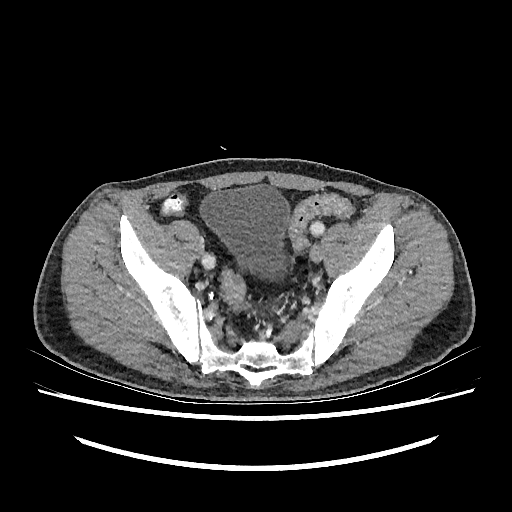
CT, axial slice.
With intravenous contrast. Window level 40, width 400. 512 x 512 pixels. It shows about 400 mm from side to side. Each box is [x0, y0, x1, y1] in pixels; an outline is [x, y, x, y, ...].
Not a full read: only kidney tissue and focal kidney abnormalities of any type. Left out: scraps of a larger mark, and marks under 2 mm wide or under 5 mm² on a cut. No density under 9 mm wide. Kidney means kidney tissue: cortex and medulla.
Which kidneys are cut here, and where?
This slice is roughly 11 cm below the level of the kidneys and shows no kidney.
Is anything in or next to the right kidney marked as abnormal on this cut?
No.
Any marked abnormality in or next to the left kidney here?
No.